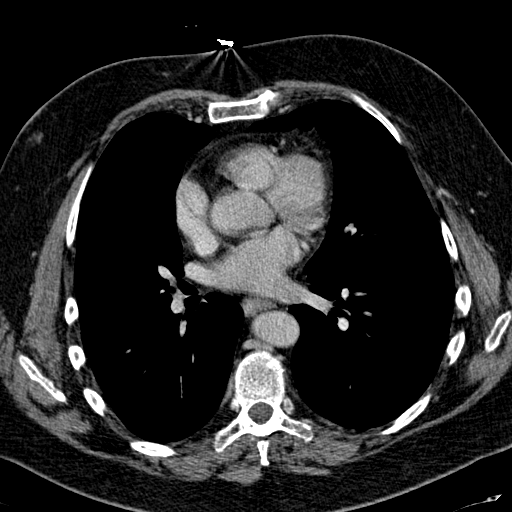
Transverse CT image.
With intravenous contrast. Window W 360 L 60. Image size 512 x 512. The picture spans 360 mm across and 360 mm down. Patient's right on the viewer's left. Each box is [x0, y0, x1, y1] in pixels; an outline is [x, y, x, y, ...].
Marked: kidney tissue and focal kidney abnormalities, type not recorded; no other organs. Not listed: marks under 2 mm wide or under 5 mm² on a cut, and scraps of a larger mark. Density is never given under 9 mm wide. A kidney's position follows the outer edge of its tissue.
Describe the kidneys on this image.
No kidney is on this slice, which lies roughly 12 cm above the level of the kidneys.